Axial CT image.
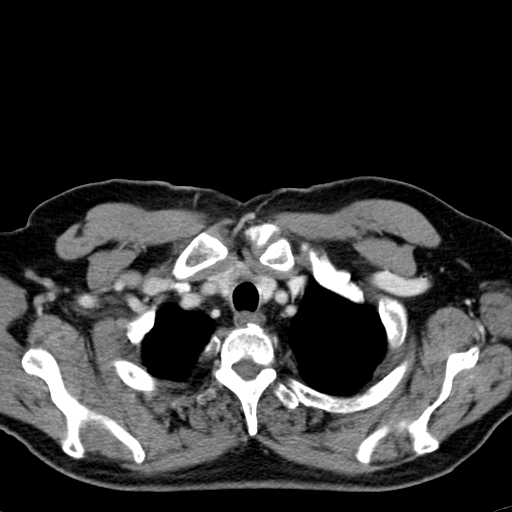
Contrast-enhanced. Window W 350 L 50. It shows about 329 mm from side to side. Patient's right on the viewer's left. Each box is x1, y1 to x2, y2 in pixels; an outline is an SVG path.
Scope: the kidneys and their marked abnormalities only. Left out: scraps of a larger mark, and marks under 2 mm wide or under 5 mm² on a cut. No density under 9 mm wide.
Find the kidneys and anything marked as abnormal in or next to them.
This slice is roughly 21 cm above the level of the kidneys and shows no kidney.